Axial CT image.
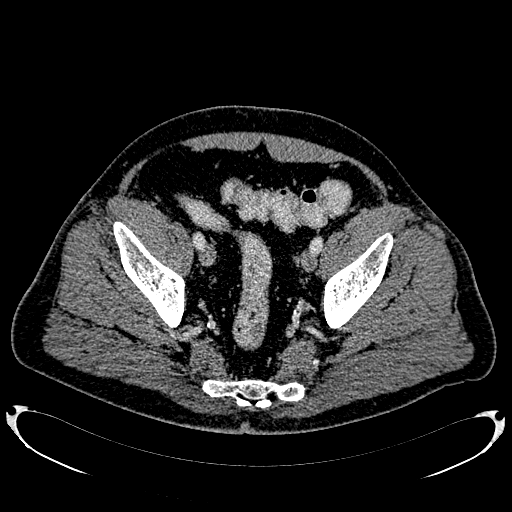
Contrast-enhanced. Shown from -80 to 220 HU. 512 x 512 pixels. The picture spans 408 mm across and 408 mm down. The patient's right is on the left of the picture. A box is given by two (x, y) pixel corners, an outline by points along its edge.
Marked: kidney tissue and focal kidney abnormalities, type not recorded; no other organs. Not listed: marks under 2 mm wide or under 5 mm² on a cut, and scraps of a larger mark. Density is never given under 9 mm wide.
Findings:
The slice lies below the level of the kidneys, by about 9 cm; no kidney tissue is cut.